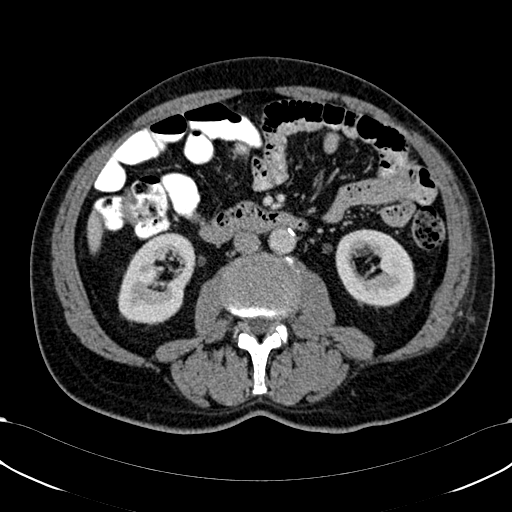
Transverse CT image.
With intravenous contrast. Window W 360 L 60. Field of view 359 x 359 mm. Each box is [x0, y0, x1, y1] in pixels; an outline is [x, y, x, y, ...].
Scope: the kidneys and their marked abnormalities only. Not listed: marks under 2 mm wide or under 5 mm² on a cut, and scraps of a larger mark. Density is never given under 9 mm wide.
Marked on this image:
Right kidney tissue: [116, 232, 197, 326]; the slice crosses its mid portion. Left kidney tissue: [334, 228, 417, 309].
No abnormality is recorded in either kidney on this cut.